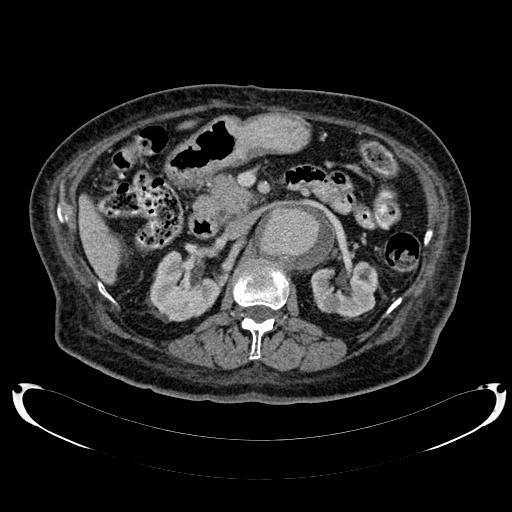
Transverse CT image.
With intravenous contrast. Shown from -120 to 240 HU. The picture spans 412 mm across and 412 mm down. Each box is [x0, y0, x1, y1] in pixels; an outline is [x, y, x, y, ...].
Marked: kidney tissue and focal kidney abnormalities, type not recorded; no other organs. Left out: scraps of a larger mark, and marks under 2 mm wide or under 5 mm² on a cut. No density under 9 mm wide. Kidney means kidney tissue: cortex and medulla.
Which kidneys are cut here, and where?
Right kidney tissue: outline [171, 252, 175, 252, 180, 256, 180, 268, 182, 271, 180, 283, 182, 285, 185, 287, 197, 287, 205, 278, 210, 278, 218, 282, 221, 286, 220, 293, 216, 300, 206, 312, 201, 315, 182, 321, 169, 320, 170, 317, 168, 315, 165, 313, 160, 313, 155, 307, 150, 295, 158, 267, 161, 261]. The left renal parenchyma is at [309, 260, 380, 319].
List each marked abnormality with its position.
Focal abnormality of the right kidney, posterolateral part, 2.7 x 1.2 cm, at [145, 294, 171, 325]; about 5 HU inside, hypodense to the adjacent parenchyma (115 HU).
The left kidney has a focal abnormality of 1.1 x 1.1 cm, anterolateral part, at [358, 267, 372, 283]; about 20 HU inside, hypodense to the adjacent parenchyma (120 HU).